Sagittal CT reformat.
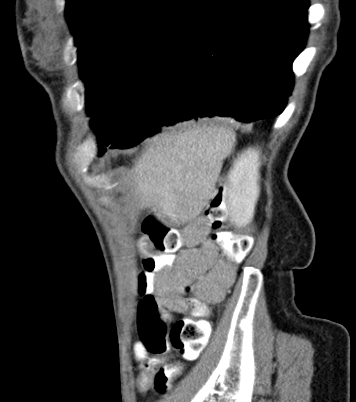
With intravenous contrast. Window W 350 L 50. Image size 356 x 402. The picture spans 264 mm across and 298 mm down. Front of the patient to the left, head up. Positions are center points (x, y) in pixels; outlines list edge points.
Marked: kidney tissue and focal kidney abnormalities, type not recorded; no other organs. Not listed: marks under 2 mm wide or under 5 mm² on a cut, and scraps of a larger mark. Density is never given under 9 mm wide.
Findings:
Left kidney tissue: outline (245, 148) (257, 148) (262, 153) (262, 168) (260, 171) (260, 194) (255, 214) (251, 223) (245, 227) (236, 229) (232, 226) (232, 221) (229, 218) (225, 207) (227, 198) (224, 187) (232, 162) (236, 156).
No abnormality is recorded in the left kidney on this cut.